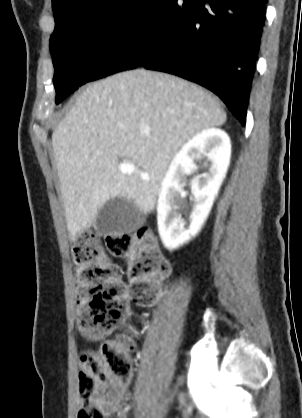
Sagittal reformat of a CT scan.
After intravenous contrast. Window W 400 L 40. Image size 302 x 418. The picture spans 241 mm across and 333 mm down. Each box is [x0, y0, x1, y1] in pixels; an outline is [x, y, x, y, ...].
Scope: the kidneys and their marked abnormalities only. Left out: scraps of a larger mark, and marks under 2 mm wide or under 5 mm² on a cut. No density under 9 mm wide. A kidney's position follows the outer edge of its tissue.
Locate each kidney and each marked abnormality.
Right kidney tissue: [155, 126, 234, 252].
The right kidney shows no marked focal abnormality here.